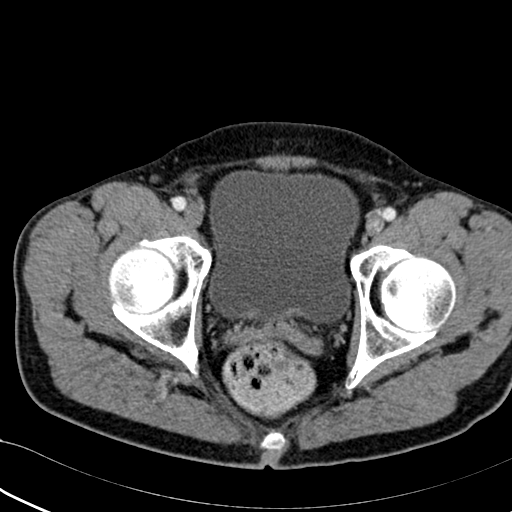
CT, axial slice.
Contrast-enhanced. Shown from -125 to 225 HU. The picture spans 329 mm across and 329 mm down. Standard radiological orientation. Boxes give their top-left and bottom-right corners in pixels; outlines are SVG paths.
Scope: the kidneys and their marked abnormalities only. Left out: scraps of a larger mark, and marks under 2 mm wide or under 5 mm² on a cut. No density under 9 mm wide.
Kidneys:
The slice lies below the level of the kidney, by roughly 17 cm; no kidney tissue is cut.